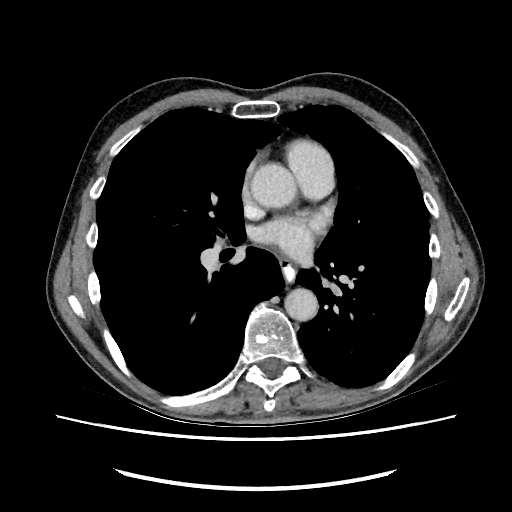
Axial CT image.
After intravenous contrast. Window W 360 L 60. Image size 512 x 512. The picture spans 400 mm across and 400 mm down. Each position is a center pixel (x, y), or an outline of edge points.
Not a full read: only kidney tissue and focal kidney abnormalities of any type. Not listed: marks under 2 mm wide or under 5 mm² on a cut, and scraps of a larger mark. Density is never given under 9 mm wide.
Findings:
The slice lies above the level of the kidneys, by about 12 cm; no kidney tissue is cut.